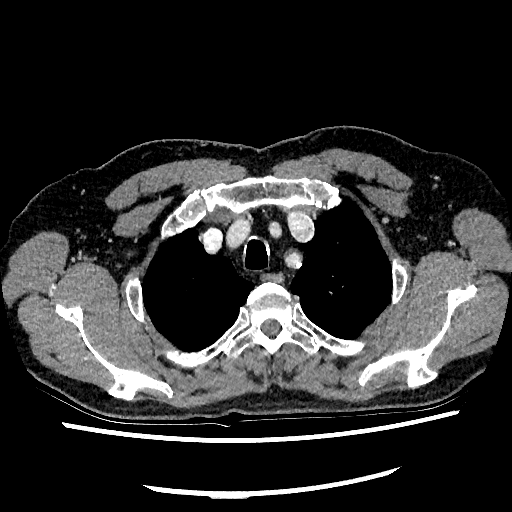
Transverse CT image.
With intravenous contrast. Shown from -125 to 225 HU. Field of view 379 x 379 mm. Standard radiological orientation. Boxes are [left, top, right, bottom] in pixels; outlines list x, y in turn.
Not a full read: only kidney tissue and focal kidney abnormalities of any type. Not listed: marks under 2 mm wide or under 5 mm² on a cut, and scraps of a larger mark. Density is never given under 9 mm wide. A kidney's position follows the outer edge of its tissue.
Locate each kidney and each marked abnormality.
This slice is roughly 25 cm above the level of the kidneys and shows no kidney.